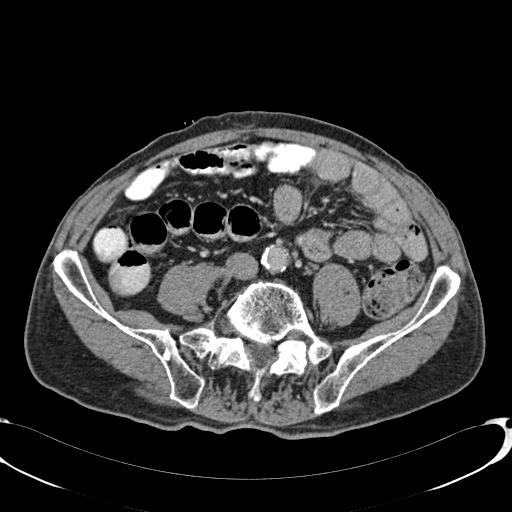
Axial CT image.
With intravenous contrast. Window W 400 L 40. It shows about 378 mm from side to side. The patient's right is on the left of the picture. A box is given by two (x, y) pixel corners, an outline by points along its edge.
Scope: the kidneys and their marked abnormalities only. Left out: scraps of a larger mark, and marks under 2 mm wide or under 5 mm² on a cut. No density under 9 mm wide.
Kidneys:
The slice lies below the level of the kidneys, by less than 3 cm; no kidney tissue is cut.